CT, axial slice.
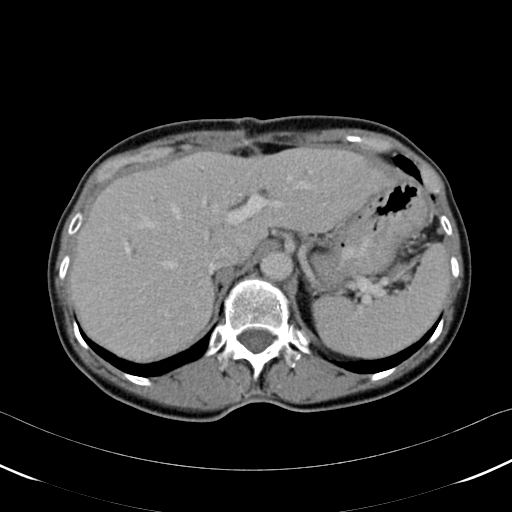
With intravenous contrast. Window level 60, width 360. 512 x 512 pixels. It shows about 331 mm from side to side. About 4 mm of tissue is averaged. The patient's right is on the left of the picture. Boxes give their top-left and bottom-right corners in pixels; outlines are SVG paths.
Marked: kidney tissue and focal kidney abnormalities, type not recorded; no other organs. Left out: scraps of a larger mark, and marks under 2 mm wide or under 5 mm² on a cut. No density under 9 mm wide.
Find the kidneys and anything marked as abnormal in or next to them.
The slice lies above the level of the kidneys, by less than 3 cm; no kidney tissue is cut.